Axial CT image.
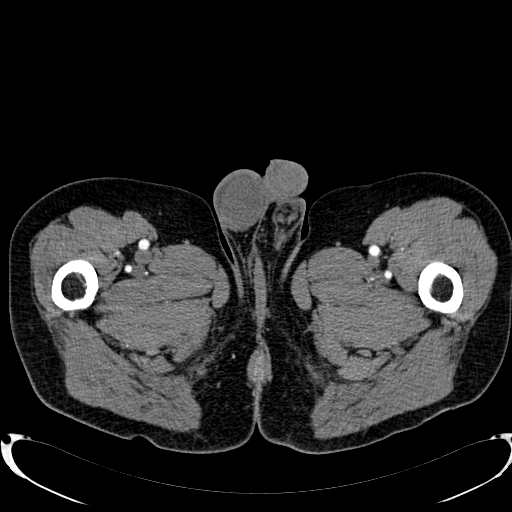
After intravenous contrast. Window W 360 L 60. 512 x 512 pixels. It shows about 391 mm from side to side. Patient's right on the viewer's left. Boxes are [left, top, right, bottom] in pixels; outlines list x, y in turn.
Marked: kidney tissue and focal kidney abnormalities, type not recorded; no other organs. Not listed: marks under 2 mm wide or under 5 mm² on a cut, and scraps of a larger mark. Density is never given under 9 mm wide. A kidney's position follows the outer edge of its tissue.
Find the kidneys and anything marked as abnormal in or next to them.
The slice lies below the level of the kidney, by roughly 25 cm; no kidney tissue is cut.